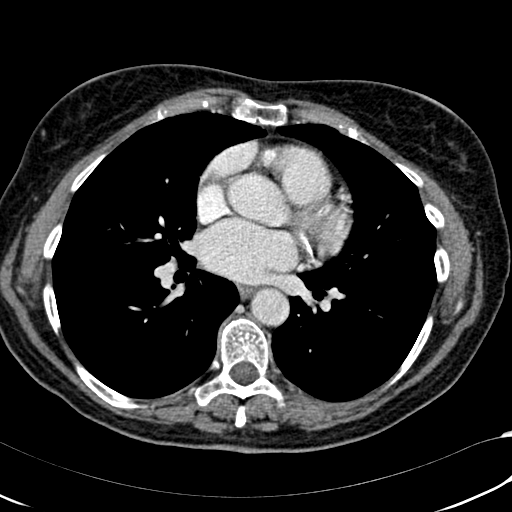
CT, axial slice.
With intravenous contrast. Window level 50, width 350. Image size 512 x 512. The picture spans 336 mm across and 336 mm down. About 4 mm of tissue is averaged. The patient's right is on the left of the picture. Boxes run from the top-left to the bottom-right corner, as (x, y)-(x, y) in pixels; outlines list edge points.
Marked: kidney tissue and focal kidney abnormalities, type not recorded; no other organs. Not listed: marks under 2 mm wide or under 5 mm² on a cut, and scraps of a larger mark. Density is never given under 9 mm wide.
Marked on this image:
No kidney is on this slice, which lies about 12 cm above the level of the kidneys.